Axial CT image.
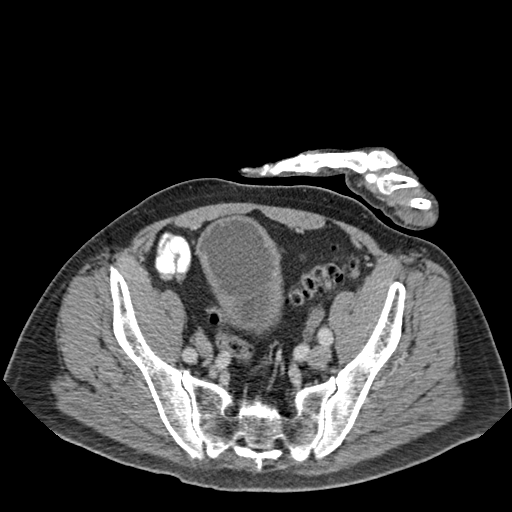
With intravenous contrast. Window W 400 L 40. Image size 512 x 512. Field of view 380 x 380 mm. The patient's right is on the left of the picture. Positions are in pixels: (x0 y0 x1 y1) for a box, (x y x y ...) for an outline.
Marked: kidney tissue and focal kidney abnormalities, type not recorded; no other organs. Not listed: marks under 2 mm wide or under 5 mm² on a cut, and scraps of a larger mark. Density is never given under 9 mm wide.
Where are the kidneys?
This slice is about 9 cm below the level of the kidney and shows no kidney.
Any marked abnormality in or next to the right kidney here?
No.
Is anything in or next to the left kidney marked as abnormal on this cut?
No.